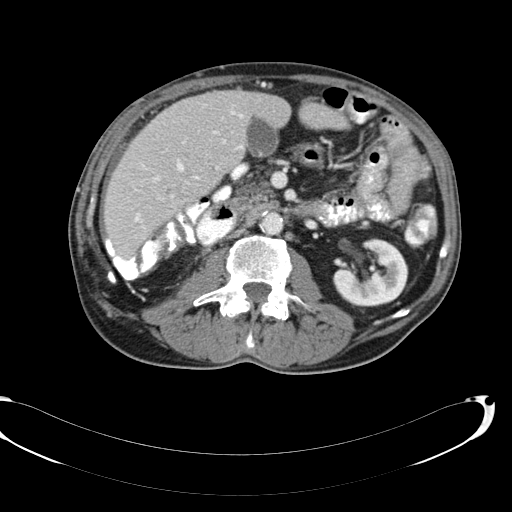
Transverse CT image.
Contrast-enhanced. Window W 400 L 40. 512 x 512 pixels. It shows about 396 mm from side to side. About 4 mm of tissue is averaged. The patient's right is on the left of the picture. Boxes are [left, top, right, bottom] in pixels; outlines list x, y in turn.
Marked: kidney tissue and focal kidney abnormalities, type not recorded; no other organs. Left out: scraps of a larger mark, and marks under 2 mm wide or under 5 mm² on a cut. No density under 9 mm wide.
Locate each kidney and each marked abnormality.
There is no right kidney. Left kidney [332, 237, 410, 308].
The left kidney shows no marked abnormality here.